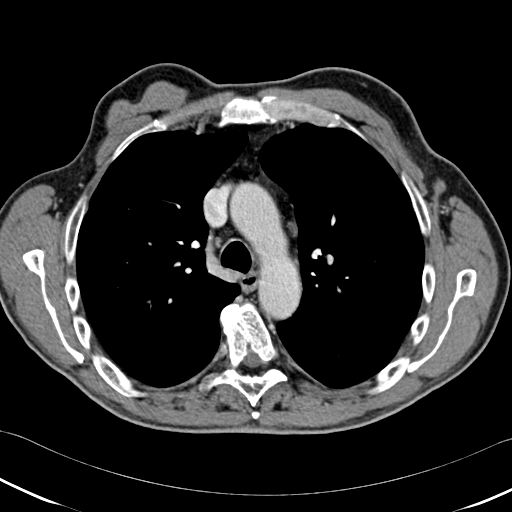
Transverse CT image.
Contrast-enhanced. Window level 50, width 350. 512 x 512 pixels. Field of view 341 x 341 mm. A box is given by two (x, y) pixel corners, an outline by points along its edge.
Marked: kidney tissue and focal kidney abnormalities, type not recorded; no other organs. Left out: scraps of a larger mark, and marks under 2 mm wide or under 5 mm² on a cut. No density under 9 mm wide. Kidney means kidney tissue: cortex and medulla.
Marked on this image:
No kidney is on this slice, which lies about 16 cm above the level of the kidneys.